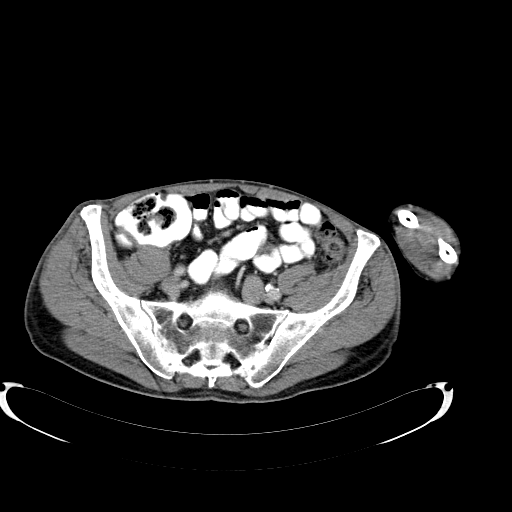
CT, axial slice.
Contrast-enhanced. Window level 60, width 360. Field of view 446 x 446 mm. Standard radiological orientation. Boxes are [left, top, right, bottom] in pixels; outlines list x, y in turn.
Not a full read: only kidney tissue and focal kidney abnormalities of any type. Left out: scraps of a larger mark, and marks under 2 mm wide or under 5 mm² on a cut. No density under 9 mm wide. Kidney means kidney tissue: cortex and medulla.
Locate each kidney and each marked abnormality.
No kidney is on this slice, which lies about 8 cm below the level of the kidneys.